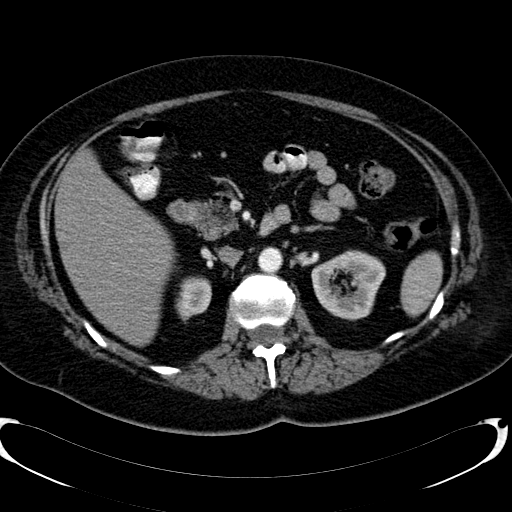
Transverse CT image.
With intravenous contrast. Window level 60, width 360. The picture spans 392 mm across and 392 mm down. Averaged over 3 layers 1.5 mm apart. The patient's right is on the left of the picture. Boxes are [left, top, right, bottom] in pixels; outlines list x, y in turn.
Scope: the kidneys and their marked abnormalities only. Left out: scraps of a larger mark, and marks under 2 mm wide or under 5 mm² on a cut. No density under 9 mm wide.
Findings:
Right kidney tissue: [174, 275, 213, 321]. The left renal parenchyma is at [310, 249, 388, 321].
No focal abnormality is marked in either kidney on this image.